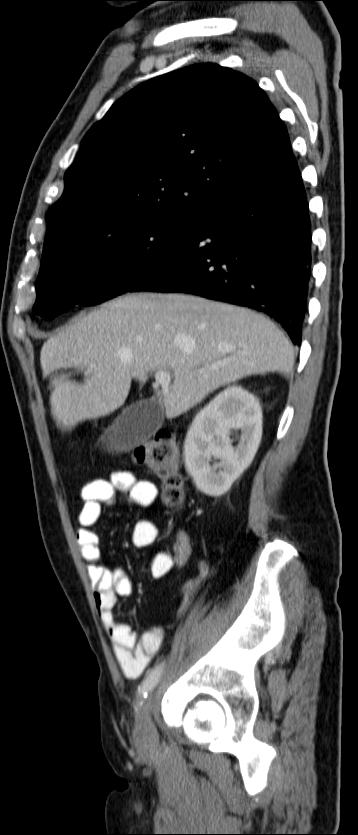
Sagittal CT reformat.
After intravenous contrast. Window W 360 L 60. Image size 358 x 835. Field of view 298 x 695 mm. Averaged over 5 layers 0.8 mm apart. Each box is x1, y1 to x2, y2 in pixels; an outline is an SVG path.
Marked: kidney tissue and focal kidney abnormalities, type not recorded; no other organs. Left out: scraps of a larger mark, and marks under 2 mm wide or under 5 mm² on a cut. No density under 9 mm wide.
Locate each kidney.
Right kidney tissue: outline M233 385H240L246 388L258 400L263 415L262 439L260 441L254 460L243 474L224 494L212 497L198 489L189 476L185 465L183 446L187 433L197 413L220 392Z.
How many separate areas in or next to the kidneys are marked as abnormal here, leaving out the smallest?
None.
The right kidney shows no marked lesion here.